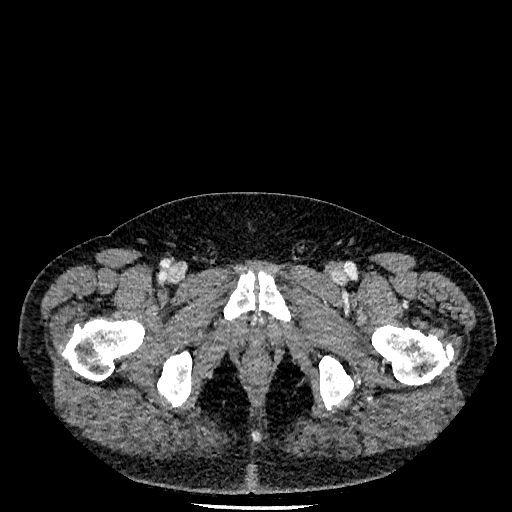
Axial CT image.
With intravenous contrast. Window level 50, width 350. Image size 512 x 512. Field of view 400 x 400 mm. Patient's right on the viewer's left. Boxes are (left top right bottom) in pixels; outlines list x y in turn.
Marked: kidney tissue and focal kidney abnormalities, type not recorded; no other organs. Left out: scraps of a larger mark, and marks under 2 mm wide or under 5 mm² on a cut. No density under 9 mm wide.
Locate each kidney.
The slice lies below the level of the kidney, by about 19 cm; no kidney tissue is cut.
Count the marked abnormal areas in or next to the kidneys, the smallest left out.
None.